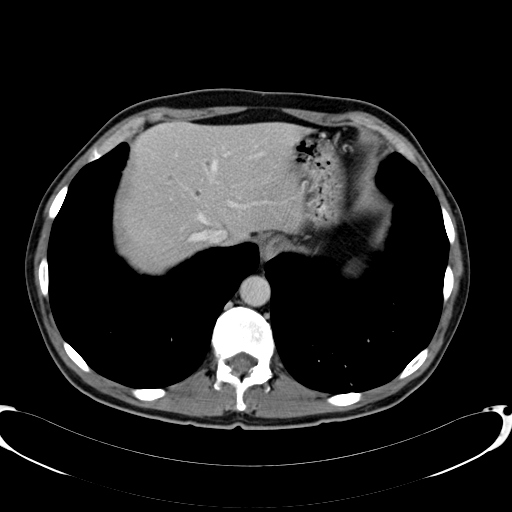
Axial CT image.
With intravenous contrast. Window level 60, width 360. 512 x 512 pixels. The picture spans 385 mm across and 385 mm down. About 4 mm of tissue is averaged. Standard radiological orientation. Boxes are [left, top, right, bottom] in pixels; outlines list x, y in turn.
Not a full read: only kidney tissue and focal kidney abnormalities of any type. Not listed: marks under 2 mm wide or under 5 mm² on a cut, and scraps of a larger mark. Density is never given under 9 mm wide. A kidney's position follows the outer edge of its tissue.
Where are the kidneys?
No kidney is on this slice, which lies about 4 cm above the level of the kidneys.
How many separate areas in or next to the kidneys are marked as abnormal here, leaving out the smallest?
None.